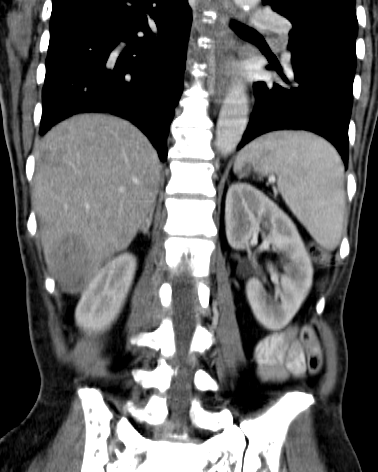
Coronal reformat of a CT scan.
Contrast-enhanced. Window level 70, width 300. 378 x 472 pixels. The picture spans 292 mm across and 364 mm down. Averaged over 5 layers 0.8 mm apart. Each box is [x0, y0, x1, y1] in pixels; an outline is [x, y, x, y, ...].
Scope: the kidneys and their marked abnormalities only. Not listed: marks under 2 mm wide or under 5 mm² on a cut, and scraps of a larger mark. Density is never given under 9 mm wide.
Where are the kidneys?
The right renal parenchyma is at [74, 249, 138, 331]. Left kidney [224, 181, 314, 333].
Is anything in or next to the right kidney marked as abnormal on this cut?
No. No focal abnormality is marked in the right kidney on this image.
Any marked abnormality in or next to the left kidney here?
No. The left kidney shows no marked lesion here.